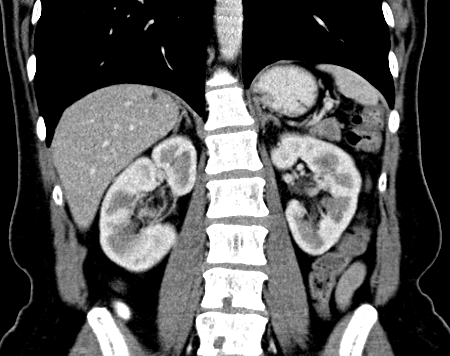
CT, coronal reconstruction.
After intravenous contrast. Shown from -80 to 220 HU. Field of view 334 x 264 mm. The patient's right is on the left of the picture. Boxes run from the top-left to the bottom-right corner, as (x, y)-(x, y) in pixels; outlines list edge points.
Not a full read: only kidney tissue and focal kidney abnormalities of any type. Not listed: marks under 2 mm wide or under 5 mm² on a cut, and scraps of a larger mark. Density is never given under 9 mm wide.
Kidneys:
The right renal parenchyma is at (98, 135)-(199, 273). The left renal parenchyma is at (269, 134)-(363, 257).
No lesion is recorded in either kidney on this cut.